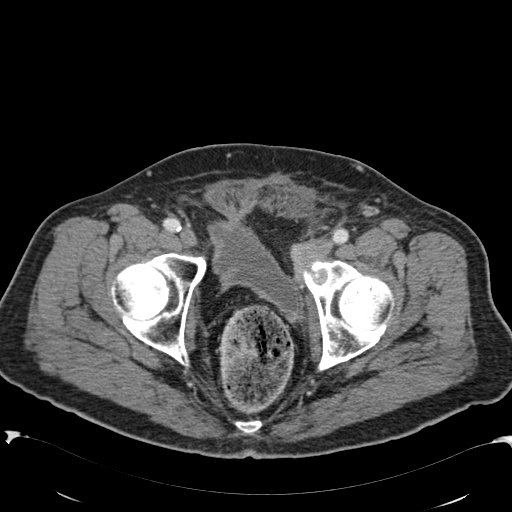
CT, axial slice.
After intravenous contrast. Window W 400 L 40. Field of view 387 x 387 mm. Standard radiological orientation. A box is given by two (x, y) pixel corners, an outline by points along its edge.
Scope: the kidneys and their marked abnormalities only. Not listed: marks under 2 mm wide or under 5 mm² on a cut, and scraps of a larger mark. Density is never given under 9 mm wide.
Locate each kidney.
The slice lies below the level of the kidneys, by about 17 cm; no kidney tissue is cut.
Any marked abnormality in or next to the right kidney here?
No.
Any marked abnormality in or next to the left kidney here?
No.